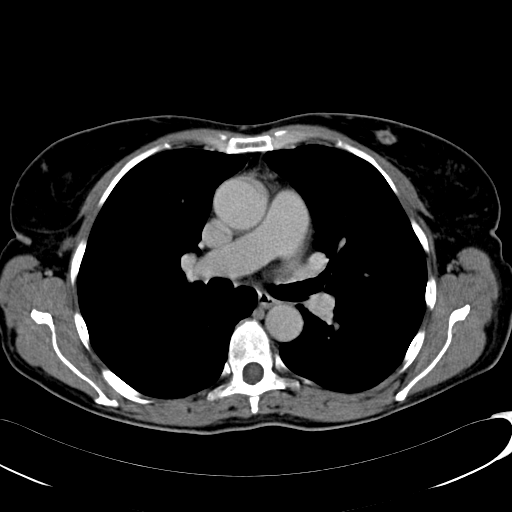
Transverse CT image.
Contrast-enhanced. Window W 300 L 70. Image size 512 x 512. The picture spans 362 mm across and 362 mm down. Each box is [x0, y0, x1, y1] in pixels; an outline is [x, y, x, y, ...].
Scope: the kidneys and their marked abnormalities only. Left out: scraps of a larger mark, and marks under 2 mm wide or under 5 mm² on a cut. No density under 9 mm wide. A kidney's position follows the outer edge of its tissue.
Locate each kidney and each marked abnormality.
The slice lies above the level of the kidneys, by about 12 cm; no kidney tissue is cut.